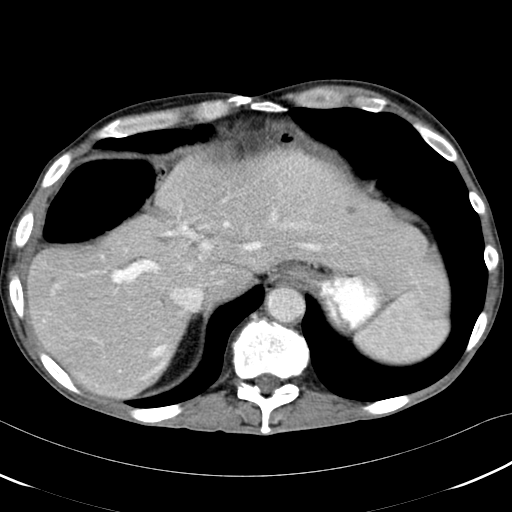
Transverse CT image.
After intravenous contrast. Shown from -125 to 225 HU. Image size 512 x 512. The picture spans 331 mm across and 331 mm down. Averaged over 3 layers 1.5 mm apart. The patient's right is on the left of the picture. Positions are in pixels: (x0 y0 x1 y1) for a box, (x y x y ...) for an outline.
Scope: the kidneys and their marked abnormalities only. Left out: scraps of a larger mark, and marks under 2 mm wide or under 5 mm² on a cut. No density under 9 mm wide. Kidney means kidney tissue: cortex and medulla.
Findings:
The slice lies above the level of the kidneys, by less than 3 cm; no kidney tissue is cut.